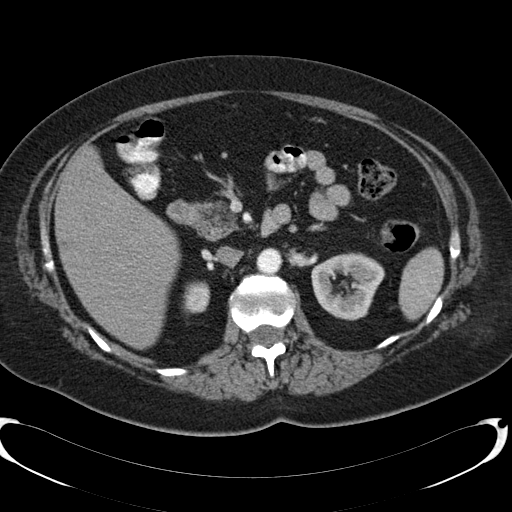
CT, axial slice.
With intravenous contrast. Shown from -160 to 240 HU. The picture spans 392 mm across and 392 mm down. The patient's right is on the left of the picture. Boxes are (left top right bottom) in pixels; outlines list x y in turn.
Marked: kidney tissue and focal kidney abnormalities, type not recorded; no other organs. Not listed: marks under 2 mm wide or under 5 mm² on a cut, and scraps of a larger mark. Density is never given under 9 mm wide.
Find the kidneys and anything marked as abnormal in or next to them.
Right kidney tissue: (182 280 212 315). Left kidney (310 252 386 322).
No focal lesion is recorded in either kidney on this cut.